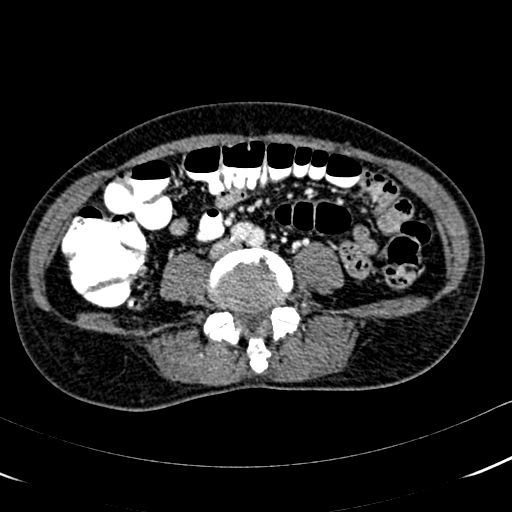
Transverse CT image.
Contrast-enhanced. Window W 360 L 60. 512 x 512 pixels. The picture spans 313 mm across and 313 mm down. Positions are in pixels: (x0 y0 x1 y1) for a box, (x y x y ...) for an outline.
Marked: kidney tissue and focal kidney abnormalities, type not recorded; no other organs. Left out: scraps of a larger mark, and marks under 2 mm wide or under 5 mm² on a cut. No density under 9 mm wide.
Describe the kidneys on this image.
This slice is roughly 3 cm below the level of the kidneys and shows no kidney.